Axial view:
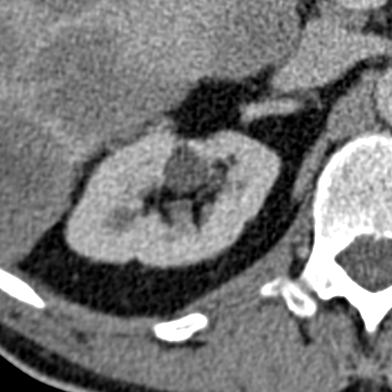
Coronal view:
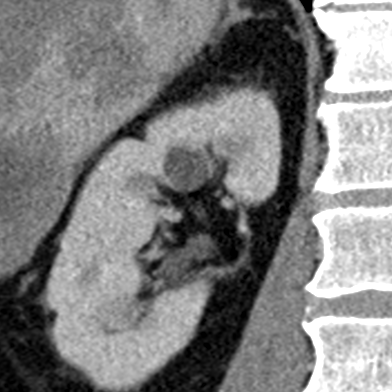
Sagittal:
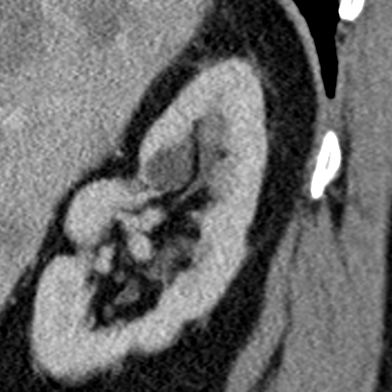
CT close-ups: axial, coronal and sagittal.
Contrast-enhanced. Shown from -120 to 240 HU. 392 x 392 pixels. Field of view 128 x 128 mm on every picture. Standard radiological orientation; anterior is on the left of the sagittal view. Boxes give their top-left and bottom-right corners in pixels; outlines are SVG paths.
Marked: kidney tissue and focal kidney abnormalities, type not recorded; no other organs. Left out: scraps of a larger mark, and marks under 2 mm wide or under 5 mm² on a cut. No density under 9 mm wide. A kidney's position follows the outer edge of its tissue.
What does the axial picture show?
Right kidney tissue: outline M164 124L171 125L174 133L181 136L182 140L175 147L164 166V183L169 185V190L155 194L148 203V210L154 212L161 218L174 211H188L198 224H202L204 214L207 210L206 208L213 203L216 193H219L221 200L222 197V189L225 181L224 173L214 162H208L200 158L188 146V141L209 139L211 136L228 133L244 135L248 139L261 143L265 148L274 152L280 161L278 178L273 182L271 191L264 196L262 206L258 208L255 216L248 220L244 231L241 232L228 247L211 257L195 263L158 267L155 265H144L143 260L139 258L131 259L128 263H115L112 261L93 260L92 257L84 256L80 252L75 251L68 239V227L74 209L79 205L82 194L97 168L106 158L112 156L117 149L129 146L131 143L137 141L140 136L154 131L158 125Z.
Right renal lesion, at x1=110 y1=205 x2=139 y2=233; seen only at its margin on this cut. 18 x 16 mm lesion of the right kidney, anteromedial part, at x1=162 y1=139 x2=219 y2=193; mean about 10 HU, close to water in density.
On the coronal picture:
Right kidney tissue: outline M242 90L257 91L266 95L270 99L273 110L277 115L282 144V159L277 184L268 198L255 204L242 202L230 187L228 177L221 165L214 158L211 156L206 157L200 150L183 146H174L168 151L164 162V174L167 185H162L158 189L160 198L159 213L153 229L148 234L145 243L140 247L134 259V263L140 277L137 296L143 307L142 313L144 314L152 303L164 293L176 288L203 282L206 287L204 302L200 308L195 328L187 344L159 372L145 383L130 389H107L101 387L74 365L56 343L54 330L57 314L47 298L51 273L59 252L63 247L65 233L70 226L74 210L80 200L83 189L93 175L99 162L115 145L126 139L143 137L149 127L159 117L179 108L196 105L201 102L213 100L223 94Z.
18 x 15 mm lesion of the right kidney, at x1=161 y1=144 x2=219 y2=193.
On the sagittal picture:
Right kidney tissue: outline M230 57L245 60L252 72L260 77L263 90L266 146L263 175L259 185L254 213L247 230L246 246L238 270L223 295L206 316L199 321L185 324L173 340L164 347L151 351L135 350L127 354L115 365L93 373L85 379L67 381L51 374L42 366L33 350V314L35 299L42 276L51 262L59 257H72L81 249V246L69 232V214L76 197L83 190L93 183L108 180L124 181L136 187L138 185L135 183L136 178L144 174L147 178L146 185L152 189L151 194L137 197L126 207L101 232L88 250L90 270L87 286L89 293L87 312L94 330L98 331L117 324L131 323L146 315L156 307L166 289L191 263L193 246L200 236L201 219L209 204L214 199L212 192V163L213 161L223 158V152L214 138L197 130L183 147L164 148L146 164L142 163L141 152L150 130L172 105L176 97L208 66L218 60Z.
18 x 13 mm lesion of the right kidney, at x1=141 y1=145 x2=193 y2=192.
Axial x1=162 y1=139 x2=219 y2=193, coronal x1=161 y1=144 x2=219 y2=193 and sagittal x1=141 y1=145 x2=193 y2=192 show the same lesion: right kidney, anteromedial part, at the junction of the interpolar region and upper pole, 18 x 16 x 15 mm (transverse x AP x craniocaudal).